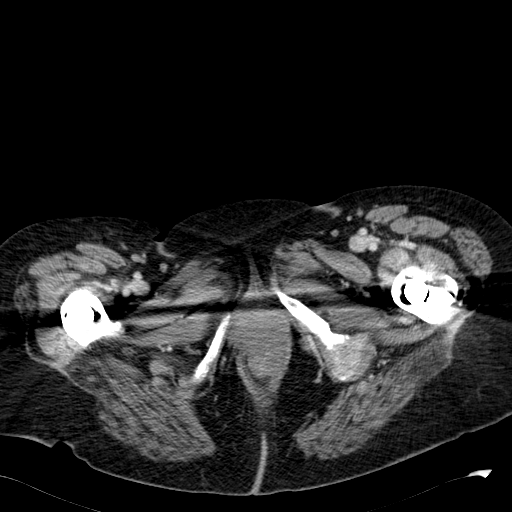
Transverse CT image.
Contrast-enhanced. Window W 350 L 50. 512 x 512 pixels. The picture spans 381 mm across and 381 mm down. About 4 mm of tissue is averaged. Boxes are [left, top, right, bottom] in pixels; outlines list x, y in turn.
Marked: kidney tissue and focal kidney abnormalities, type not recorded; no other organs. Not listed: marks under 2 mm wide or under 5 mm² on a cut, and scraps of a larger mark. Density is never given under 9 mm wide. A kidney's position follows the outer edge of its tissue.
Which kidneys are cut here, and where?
This slice is about 19 cm below the level of the kidneys and shows no kidney.
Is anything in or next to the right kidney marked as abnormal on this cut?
No.
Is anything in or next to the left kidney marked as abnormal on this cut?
No.